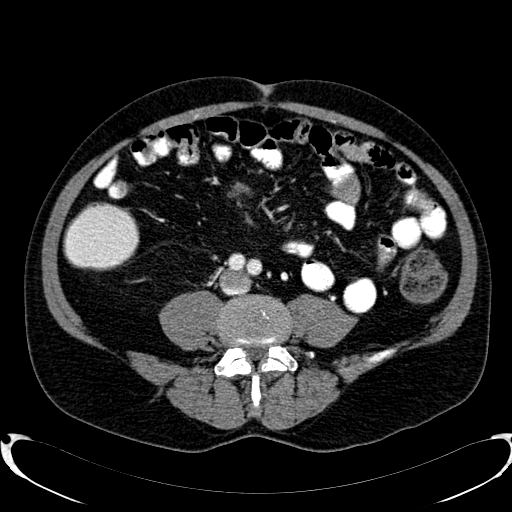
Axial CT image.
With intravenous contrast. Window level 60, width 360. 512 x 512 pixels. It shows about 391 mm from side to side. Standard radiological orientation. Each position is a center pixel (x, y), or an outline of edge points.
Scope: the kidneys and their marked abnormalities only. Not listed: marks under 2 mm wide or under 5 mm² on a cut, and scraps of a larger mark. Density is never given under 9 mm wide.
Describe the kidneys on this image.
The slice lies below the level of the kidney, by less than 3 cm; no kidney tissue is cut.